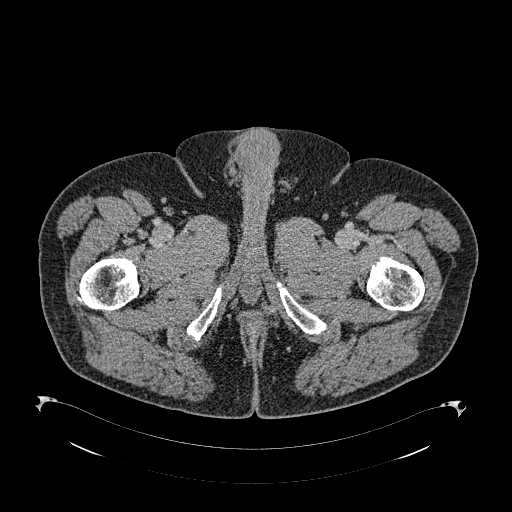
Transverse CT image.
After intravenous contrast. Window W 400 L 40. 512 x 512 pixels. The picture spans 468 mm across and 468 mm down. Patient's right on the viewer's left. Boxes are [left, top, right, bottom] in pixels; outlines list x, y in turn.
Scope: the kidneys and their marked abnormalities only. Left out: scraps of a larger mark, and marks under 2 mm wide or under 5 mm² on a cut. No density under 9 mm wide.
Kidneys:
The slice lies below the level of the kidneys, by roughly 28 cm; no kidney tissue is cut.